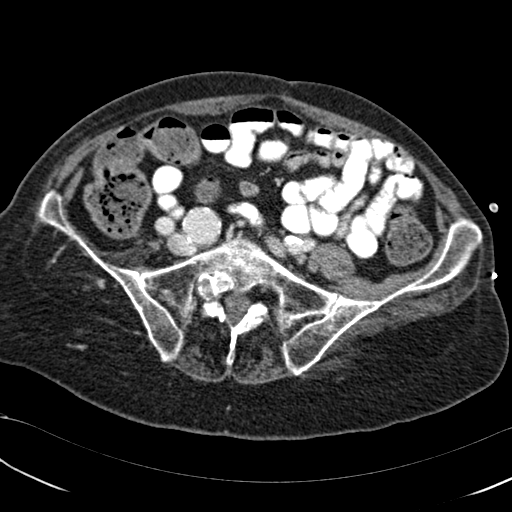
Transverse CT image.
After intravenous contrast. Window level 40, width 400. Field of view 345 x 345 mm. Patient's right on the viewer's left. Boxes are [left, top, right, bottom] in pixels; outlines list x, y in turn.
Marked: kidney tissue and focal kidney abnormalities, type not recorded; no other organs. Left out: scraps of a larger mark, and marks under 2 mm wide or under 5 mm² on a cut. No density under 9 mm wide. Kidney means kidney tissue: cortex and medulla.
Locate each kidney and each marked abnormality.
This slice is roughly 8 cm below the level of the kidney and shows no kidney.